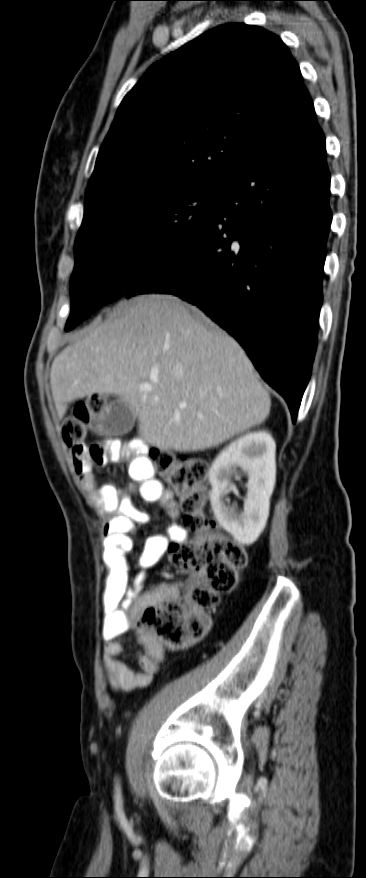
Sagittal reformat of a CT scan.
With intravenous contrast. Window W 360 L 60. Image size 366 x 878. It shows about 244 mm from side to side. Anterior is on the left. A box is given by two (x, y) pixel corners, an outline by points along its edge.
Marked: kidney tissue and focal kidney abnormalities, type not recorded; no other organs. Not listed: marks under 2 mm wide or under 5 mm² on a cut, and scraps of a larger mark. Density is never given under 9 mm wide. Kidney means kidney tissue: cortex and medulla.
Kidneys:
Right kidney (207, 429)-(278, 548).
No focal lesion is recorded in the right kidney on this cut.